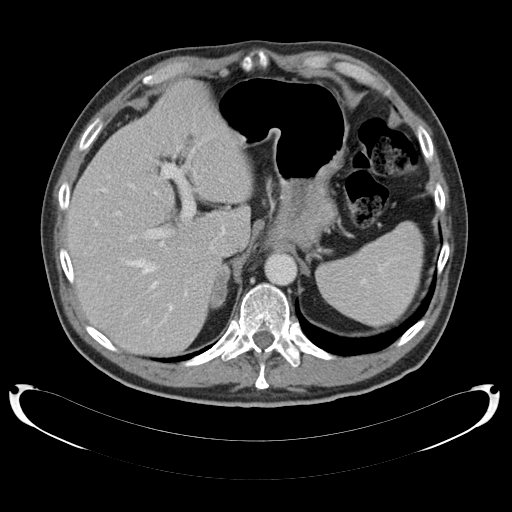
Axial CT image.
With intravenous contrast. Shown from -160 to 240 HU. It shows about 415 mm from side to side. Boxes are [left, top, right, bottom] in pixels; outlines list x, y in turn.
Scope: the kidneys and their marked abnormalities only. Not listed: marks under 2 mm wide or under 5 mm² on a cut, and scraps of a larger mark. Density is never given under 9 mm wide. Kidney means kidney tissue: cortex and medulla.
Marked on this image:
This slice is roughly 3 cm above the level of the kidneys and shows no kidney.